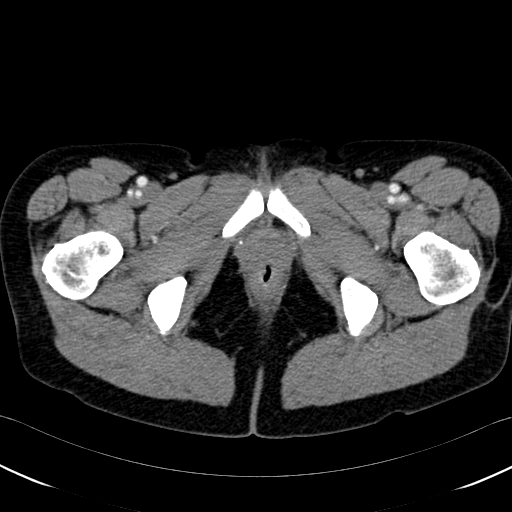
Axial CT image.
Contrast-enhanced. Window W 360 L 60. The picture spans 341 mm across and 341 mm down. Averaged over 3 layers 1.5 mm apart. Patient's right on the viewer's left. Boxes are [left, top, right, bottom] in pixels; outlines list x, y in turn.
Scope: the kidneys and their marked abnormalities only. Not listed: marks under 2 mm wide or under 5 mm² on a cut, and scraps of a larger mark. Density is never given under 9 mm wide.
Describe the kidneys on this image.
The slice lies below the level of the kidneys, by about 22 cm; no kidney tissue is cut.